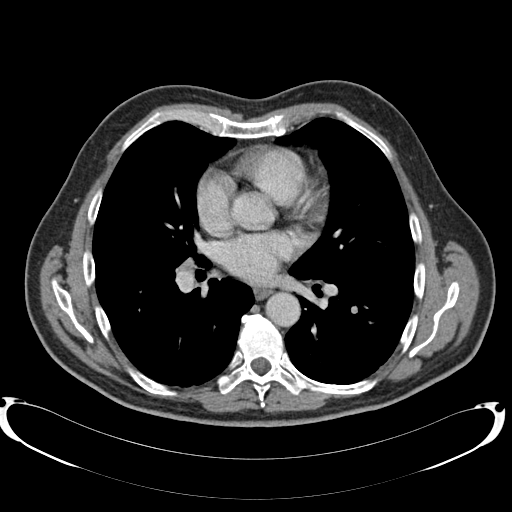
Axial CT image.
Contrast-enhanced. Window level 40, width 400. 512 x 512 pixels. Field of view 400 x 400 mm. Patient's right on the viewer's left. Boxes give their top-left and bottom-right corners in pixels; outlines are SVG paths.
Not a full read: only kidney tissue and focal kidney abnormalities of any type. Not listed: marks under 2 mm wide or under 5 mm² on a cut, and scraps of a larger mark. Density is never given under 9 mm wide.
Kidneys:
This slice is roughly 11 cm above the level of the kidneys and shows no kidney.